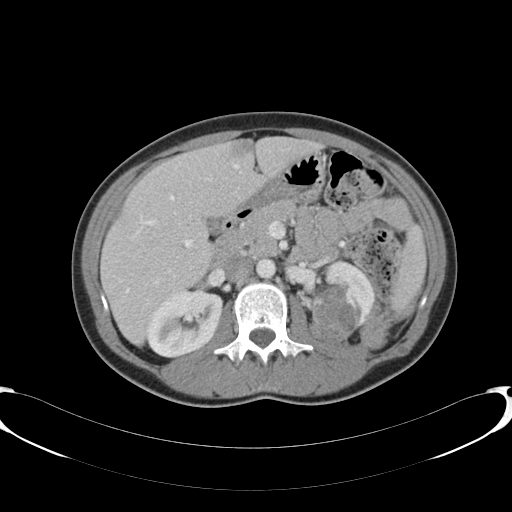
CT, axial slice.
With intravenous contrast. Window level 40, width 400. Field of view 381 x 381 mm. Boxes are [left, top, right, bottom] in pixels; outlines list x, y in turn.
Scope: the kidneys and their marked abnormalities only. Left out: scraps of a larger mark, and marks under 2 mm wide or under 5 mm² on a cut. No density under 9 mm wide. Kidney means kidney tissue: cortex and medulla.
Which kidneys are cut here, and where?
The right renal parenchyma is at [147, 289, 224, 359]. Left kidney tissue: outline [335, 262, 350, 263, 347, 265, 356, 268, 368, 281, 369, 280, 369, 283, 373, 288, 374, 301, 371, 310, 364, 323, 358, 328, 355, 327, 357, 322, 356, 312, 345, 301, 344, 292, 340, 289, 331, 287, 327, 283, 326, 277, 329, 269].
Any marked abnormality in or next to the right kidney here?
No. The right kidney shows no marked focal abnormality here.
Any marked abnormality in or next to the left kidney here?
Yes. 42 mm focal abnormality of the left kidney, posteromedial part, outline [328, 288, 341, 289, 344, 291, 345, 300, 354, 308, 357, 315, 357, 323, 355, 326, 357, 328, 356, 331, 353, 331, 340, 344, 330, 343, 317, 339, 311, 334, 309, 328, 314, 320, 315, 308, 322, 302, 326, 301, 322, 295]; attenuation near 55 HU, lower than the kidney tissue beside it (about 125 HU). Focal abnormality of the left kidney, 30 mm, at [359, 308, 394, 350]; mean about 65 HU, hypodense to the adjacent parenchyma (150 HU).